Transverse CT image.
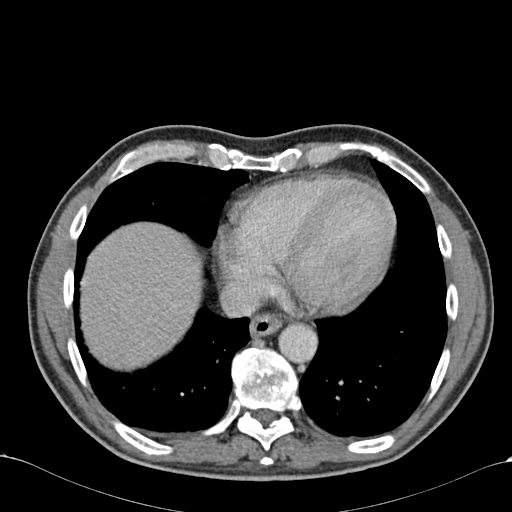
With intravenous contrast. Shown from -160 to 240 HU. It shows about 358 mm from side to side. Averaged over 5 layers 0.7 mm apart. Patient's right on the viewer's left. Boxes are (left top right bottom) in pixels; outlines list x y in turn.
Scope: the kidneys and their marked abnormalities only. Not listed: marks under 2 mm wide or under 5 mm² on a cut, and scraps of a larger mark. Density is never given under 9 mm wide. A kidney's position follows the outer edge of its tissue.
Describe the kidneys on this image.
This slice is roughly 7 cm above the level of the kidney and shows no kidney.